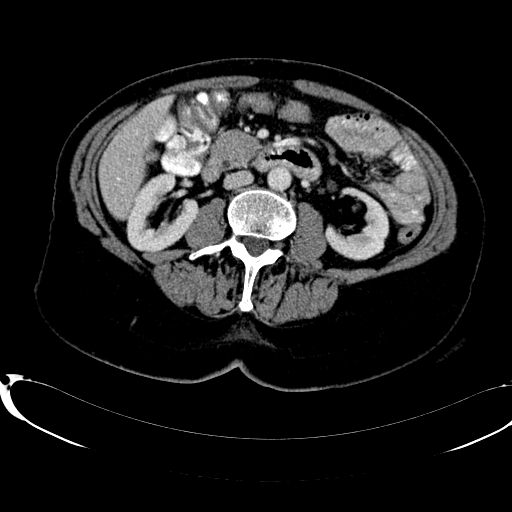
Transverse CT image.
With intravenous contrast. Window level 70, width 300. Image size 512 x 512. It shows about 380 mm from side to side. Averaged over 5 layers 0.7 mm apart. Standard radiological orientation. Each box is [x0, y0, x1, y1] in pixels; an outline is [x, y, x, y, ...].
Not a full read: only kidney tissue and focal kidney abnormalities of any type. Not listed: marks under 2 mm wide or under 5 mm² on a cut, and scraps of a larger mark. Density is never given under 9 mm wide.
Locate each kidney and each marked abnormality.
The right renal parenchyma is at [125, 172, 200, 253]. Left kidney tissue: [324, 186, 391, 262]; the slice crosses its middle third.
No lesion is recorded in either kidney on this cut.